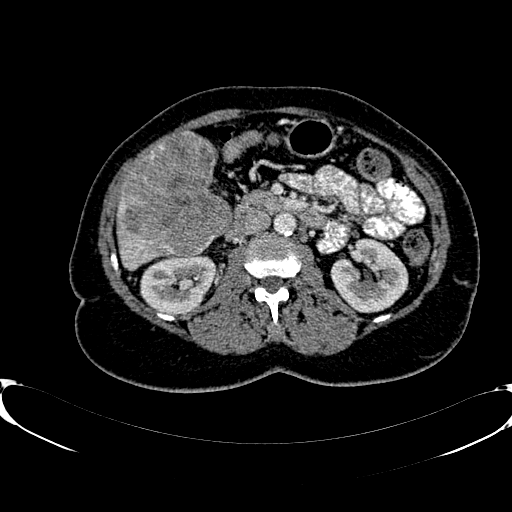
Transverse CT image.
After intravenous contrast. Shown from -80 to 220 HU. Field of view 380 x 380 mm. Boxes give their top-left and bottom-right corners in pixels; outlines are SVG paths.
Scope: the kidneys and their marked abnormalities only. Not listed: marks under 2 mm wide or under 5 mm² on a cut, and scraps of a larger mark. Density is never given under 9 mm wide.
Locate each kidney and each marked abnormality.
Right kidney tissue: outline M193 257H207L212 260L214 262L217 273L211 286L205 293L200 305L195 311L184 316H178L158 310L146 302L142 296L141 284L143 276L148 268L162 260L173 258L183 259Z. Left kidney tissue: outline M362 238H371L372 240L379 241L380 243L384 244L399 257L407 269L408 284L404 294L387 310L378 311L377 313H360L359 311L354 310L338 294V292L335 290L333 281L331 280V267L333 266L335 261L338 260H349L357 269L358 274L360 275V281L363 283H374L379 279L380 272L378 270L371 269L367 265L354 260L352 256L354 245L357 241L361 240Z; the slice crosses its interpolar region.
No abnormality is recorded in either kidney on this cut.